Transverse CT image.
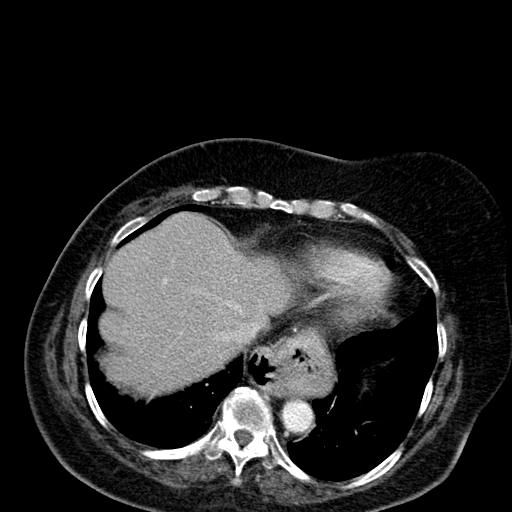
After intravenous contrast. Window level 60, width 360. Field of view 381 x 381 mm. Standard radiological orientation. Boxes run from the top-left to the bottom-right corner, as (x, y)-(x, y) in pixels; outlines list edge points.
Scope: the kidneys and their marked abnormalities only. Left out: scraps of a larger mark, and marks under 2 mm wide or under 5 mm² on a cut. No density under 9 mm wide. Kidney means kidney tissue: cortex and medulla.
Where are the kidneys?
This slice is about 4 cm above the level of the kidneys and shows no kidney.
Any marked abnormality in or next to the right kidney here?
No.
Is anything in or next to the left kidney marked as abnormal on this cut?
No.